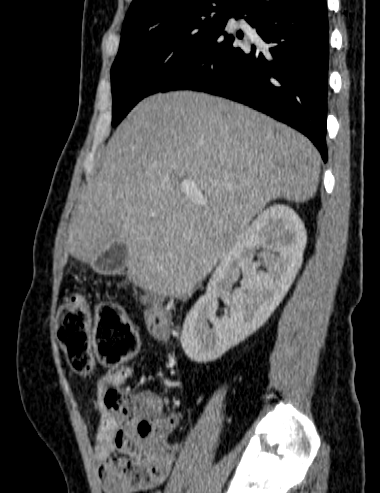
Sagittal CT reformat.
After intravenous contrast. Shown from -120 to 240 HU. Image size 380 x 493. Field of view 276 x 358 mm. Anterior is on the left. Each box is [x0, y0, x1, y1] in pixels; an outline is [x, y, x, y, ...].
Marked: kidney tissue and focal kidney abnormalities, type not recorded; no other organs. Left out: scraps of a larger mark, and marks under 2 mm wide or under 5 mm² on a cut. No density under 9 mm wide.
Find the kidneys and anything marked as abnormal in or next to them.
Right kidney tissue: [178, 202, 310, 365].
The right kidney shows no marked focal abnormality here.